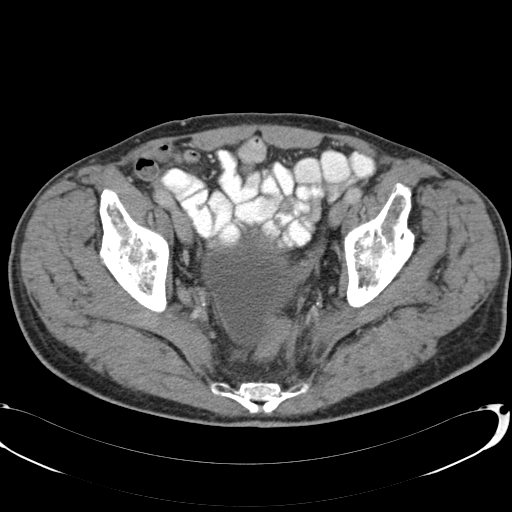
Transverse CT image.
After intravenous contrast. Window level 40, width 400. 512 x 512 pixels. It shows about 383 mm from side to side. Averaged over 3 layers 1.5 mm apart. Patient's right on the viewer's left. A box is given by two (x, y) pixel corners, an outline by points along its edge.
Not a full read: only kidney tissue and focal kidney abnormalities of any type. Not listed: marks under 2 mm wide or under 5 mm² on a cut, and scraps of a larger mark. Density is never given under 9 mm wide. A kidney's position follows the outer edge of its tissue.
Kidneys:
The slice lies below the level of the kidneys, by roughly 7 cm; no kidney tissue is cut.